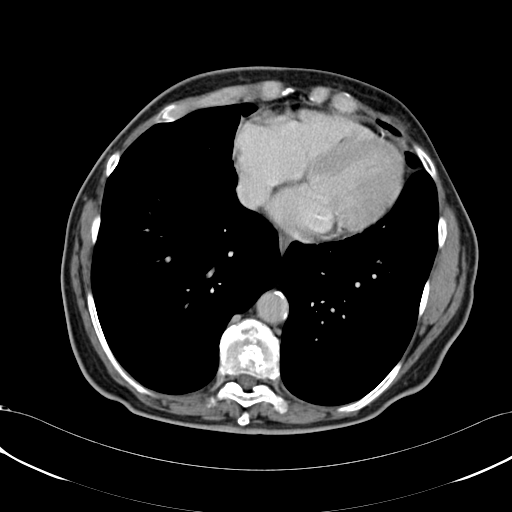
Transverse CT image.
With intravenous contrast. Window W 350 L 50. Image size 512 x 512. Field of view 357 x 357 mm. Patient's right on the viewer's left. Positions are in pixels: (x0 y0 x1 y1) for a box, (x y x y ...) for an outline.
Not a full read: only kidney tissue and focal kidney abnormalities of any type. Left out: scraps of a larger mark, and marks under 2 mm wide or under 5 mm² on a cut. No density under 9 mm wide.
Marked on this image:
The slice lies above the level of the kidneys, by about 10 cm; no kidney tissue is cut.